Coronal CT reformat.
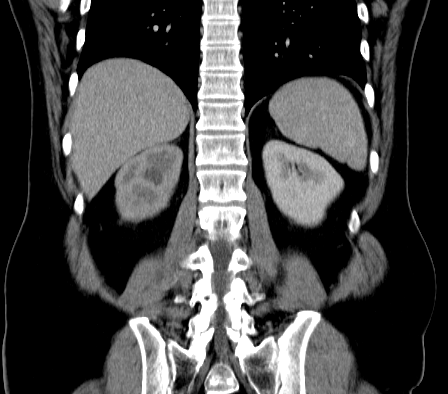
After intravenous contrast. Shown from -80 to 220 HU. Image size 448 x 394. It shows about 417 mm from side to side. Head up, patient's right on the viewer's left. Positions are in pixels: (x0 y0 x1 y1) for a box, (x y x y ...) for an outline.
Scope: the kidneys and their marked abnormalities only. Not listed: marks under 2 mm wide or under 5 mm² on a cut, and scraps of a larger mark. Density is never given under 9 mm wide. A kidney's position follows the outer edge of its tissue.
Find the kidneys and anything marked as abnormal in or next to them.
The right renal parenchyma is at (114 141 184 220). Left kidney tissue: (261 137 344 229).
No focal abnormality is marked in either kidney on this image.